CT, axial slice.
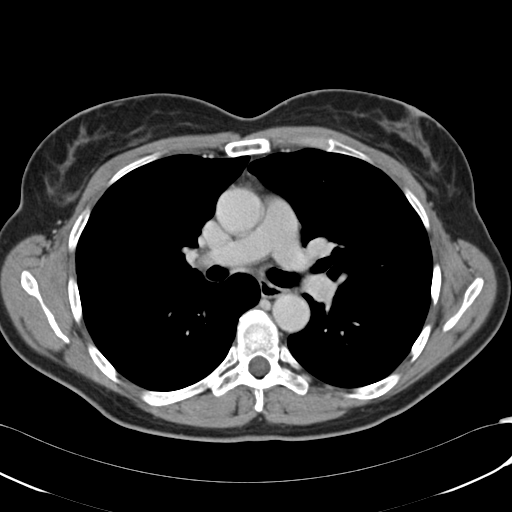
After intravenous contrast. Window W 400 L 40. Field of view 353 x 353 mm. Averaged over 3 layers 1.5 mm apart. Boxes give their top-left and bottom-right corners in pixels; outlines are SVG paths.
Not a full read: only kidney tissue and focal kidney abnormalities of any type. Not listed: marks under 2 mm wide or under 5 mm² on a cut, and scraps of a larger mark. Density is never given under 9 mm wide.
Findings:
This slice is roughly 15 cm above the level of the kidneys and shows no kidney.